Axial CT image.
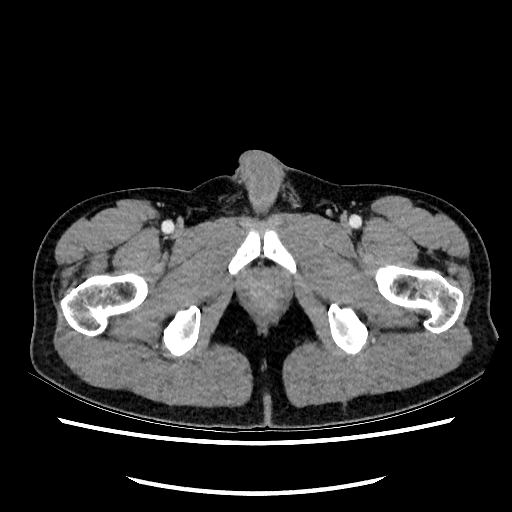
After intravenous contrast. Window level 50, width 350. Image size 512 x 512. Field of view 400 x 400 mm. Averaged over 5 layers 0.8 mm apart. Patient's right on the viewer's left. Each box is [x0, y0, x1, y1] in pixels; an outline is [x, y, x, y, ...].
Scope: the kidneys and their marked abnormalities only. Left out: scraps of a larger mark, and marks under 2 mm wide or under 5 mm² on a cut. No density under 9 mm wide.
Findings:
This slice is roughly 21 cm below the level of the kidneys and shows no kidney.